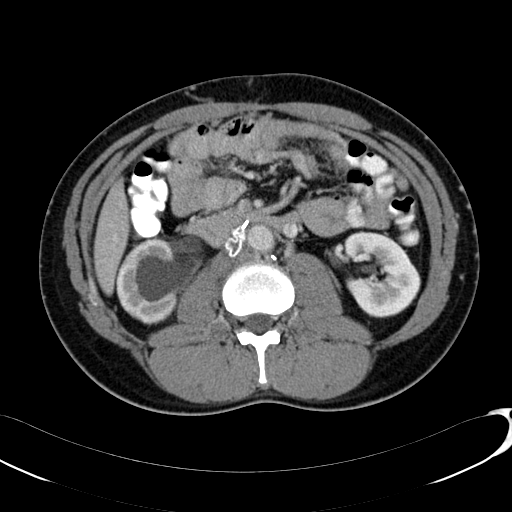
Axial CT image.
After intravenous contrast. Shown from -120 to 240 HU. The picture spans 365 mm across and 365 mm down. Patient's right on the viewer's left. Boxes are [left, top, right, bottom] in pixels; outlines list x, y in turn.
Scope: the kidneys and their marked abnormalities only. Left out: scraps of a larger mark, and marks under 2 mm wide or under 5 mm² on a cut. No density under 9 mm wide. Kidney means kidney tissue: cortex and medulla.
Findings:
Right kidney tissue: [115, 237, 179, 325]. The left renal parenchyma is at [343, 229, 422, 319].
No focal abnormality is marked in either kidney on this image.